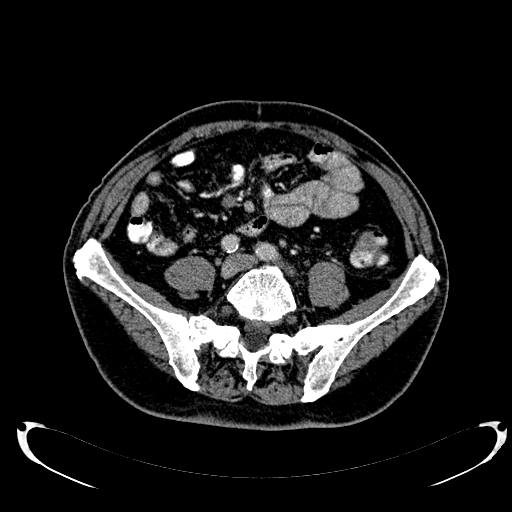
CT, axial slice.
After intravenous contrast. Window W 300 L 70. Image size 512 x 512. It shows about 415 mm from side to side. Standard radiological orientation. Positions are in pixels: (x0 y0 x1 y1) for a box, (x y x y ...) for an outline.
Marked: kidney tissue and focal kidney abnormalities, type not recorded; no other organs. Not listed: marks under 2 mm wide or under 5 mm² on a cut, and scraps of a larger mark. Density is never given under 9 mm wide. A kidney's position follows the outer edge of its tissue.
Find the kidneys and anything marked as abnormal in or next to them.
The slice lies below the level of the kidneys, by about 4 cm; no kidney tissue is cut.